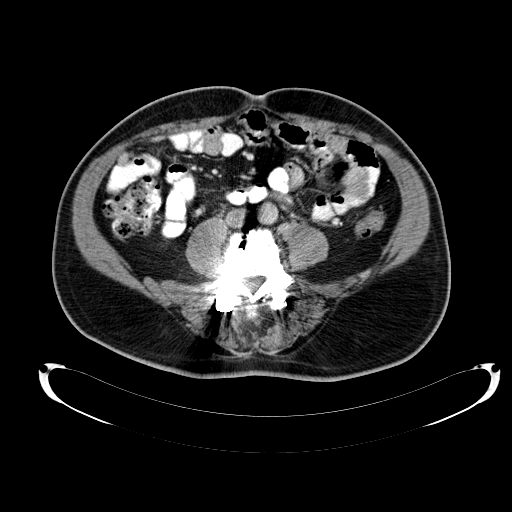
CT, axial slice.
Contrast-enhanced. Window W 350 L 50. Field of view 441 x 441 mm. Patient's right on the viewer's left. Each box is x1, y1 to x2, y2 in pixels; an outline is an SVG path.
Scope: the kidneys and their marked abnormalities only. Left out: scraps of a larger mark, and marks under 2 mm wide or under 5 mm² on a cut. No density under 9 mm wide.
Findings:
The slice lies below the level of the kidneys, by less than 3 cm; no kidney tissue is cut.